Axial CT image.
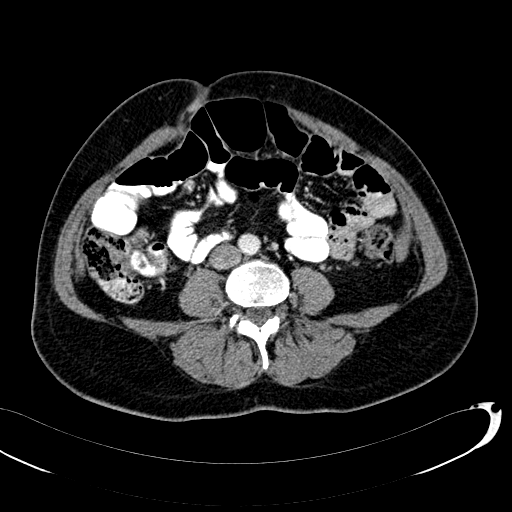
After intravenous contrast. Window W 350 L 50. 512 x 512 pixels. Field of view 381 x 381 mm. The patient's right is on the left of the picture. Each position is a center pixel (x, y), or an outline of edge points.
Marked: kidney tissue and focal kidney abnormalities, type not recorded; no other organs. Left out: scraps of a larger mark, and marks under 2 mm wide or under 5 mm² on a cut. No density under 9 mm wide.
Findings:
This slice is less than 3 cm below the level of the kidneys and shows no kidney.